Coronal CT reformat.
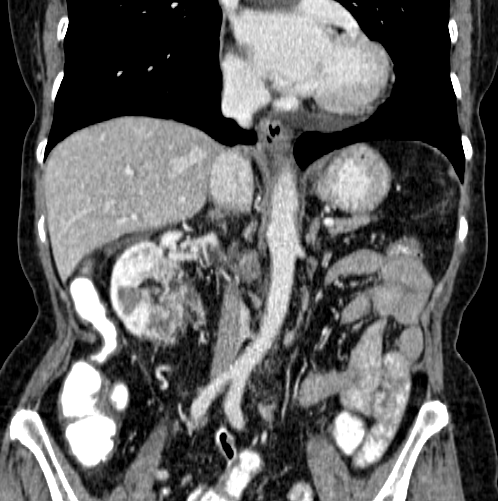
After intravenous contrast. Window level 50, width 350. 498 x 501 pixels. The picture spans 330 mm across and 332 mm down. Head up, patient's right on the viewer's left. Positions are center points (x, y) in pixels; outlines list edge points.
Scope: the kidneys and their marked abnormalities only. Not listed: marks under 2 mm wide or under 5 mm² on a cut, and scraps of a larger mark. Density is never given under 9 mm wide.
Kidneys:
Right kidney tissue: outline (166, 231) (179, 231) (182, 234) (179, 242) (175, 242) (171, 245) (168, 245) (163, 250) (163, 253) (171, 261) (169, 265) (169, 279) (163, 283) (157, 283) (153, 279) (150, 279) (146, 281) (143, 284) (148, 288) (150, 292) (150, 299) (148, 302) (149, 303) (160, 304) (162, 306) (183, 306) (184, 315) (180, 326) (171, 335) (171, 339) (167, 341) (168, 344) (157, 344) (155, 342) (149, 342) (147, 340) (144, 340) (136, 335) (131, 335) (125, 324) (117, 317) (111, 299) (110, 277) (114, 271) (114, 267) (117, 261) (125, 251) (130, 249) (134, 245) (138, 245) (142, 242) (152, 242) (157, 245) (162, 240). The left kidney is not seen on this cut.
No focal abnormality is marked in the right kidney on this image.